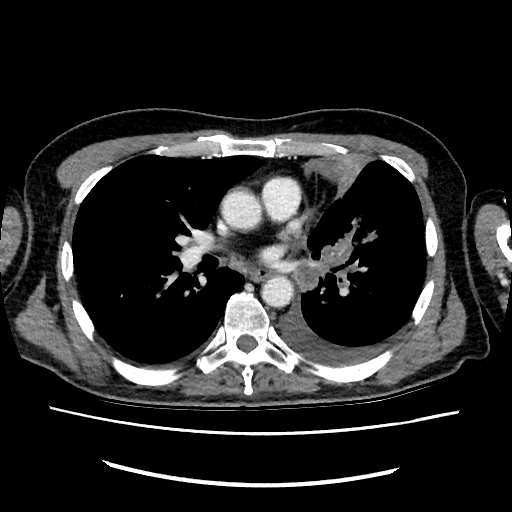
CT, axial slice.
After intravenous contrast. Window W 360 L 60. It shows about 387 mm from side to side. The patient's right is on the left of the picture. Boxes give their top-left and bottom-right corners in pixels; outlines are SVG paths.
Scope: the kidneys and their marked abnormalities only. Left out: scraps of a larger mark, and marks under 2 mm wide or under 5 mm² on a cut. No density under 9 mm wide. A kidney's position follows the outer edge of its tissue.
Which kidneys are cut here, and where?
This slice is about 15 cm above the level of the kidney and shows no kidney.
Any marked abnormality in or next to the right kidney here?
No.
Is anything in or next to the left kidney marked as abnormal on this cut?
No.